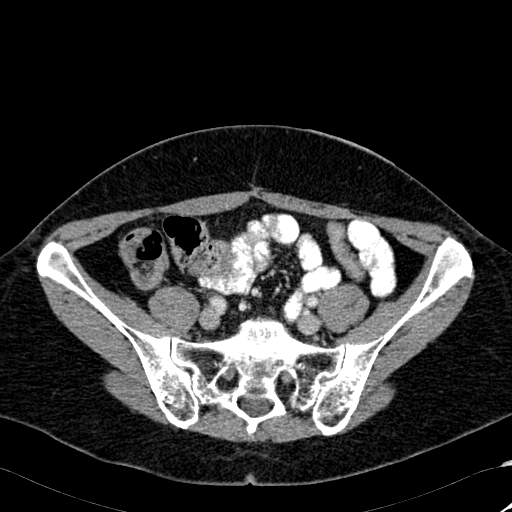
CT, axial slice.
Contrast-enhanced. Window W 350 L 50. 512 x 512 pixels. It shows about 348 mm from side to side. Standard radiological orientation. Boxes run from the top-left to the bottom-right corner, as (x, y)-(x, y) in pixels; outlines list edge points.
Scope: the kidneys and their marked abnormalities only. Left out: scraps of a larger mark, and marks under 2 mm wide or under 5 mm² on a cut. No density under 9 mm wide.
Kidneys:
No kidney is on this slice, which lies roughly 3 cm below the level of the kidneys.